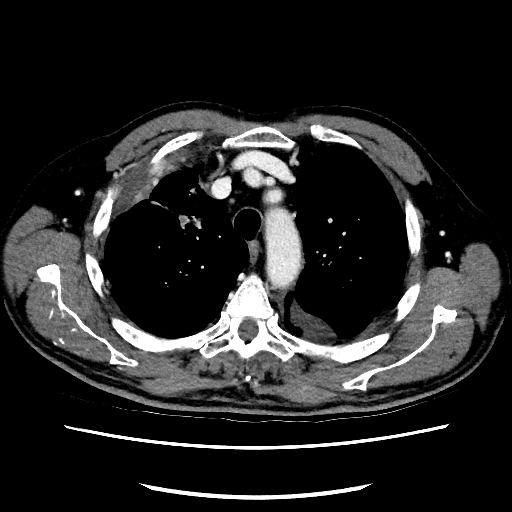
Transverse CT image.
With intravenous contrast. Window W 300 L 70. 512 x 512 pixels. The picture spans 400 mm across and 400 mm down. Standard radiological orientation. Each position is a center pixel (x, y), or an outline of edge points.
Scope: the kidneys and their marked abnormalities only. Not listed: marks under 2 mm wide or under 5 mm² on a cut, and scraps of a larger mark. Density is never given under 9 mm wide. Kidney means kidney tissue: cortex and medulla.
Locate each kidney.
No kidney is on this slice, which lies about 18 cm above the level of the kidneys.
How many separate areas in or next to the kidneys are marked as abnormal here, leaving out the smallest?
None.